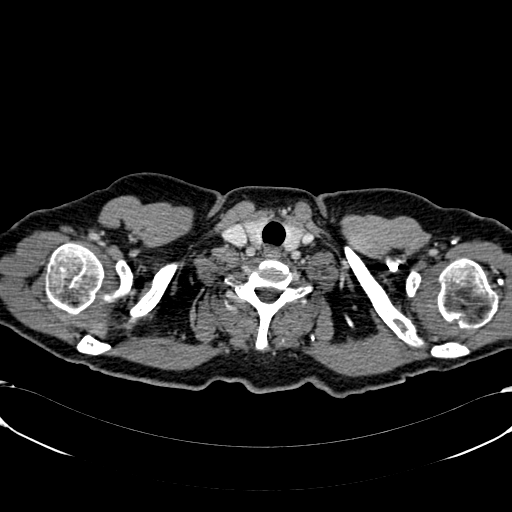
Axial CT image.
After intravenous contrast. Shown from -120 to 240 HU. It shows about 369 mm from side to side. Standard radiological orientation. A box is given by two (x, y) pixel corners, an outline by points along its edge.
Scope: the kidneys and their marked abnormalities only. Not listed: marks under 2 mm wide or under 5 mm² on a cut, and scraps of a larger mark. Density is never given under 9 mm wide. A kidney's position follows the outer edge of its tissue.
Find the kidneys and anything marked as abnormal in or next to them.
The slice lies above the level of the kidneys, by about 25 cm; no kidney tissue is cut.